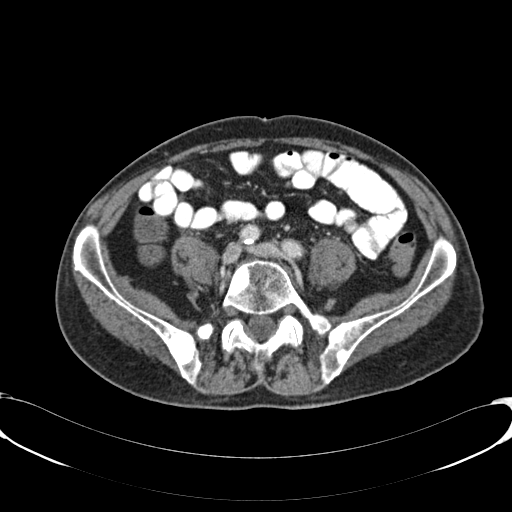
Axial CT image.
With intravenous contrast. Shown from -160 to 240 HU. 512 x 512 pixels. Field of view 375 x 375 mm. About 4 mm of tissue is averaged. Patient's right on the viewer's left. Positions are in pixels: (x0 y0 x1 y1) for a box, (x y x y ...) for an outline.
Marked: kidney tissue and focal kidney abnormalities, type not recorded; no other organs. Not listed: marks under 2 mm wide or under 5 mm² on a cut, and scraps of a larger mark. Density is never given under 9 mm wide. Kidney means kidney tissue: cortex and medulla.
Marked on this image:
The slice lies below the level of the kidneys, by roughly 6 cm; no kidney tissue is cut.